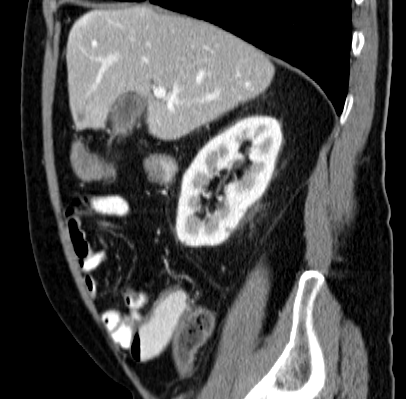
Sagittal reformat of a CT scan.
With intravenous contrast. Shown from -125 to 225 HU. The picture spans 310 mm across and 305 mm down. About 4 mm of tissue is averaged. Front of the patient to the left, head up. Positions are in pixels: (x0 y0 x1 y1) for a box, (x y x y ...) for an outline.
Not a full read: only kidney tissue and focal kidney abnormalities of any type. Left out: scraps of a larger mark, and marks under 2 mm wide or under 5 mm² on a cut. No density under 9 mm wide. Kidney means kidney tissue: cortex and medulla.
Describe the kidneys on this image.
Right kidney tissue: (174 114 285 249).
| Finding and side | Description | Size on this cut | Attenuation | Position |
|---|---|---|---|---|
| focal abnormality, right kidney | smaller than 5 mm in this plane | - | - | (181 240 187 245) |
| focal abnormality, right kidney | smaller than 5 mm in this plane | - | - | (224 227 232 233) |